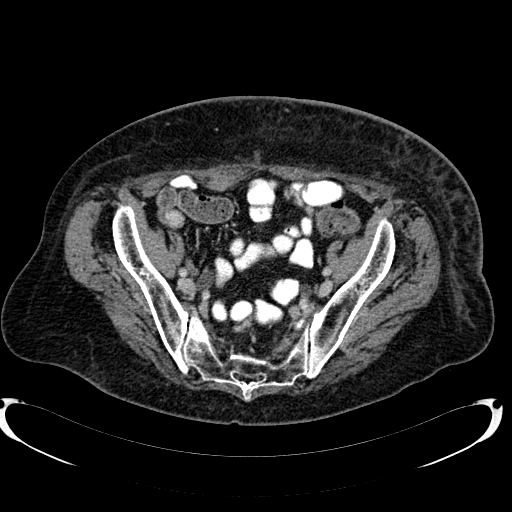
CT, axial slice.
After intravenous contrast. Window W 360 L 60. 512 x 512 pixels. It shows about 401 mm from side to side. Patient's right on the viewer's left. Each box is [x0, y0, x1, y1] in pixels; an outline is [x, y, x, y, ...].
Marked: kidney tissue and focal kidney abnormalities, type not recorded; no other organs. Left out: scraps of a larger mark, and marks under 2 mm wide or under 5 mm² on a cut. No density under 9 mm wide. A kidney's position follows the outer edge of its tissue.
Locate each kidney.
No kidney is on this slice, which lies about 8 cm below the level of the kidneys.
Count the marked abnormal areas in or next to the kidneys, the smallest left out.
None.